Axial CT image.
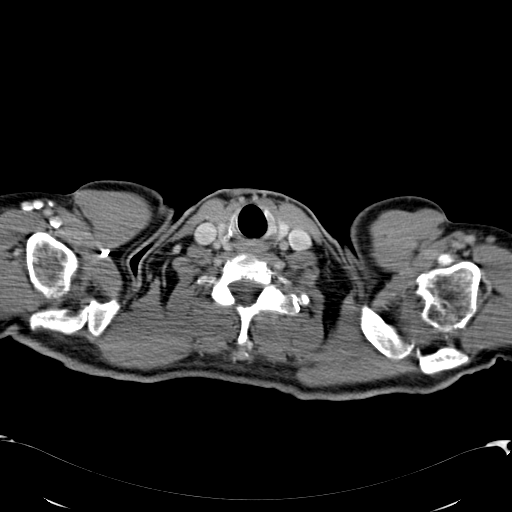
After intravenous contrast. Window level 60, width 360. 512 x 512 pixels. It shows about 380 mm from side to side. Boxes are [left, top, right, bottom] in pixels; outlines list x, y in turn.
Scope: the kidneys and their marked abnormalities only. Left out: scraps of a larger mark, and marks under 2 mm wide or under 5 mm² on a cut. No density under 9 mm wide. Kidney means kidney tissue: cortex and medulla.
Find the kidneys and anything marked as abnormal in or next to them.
No kidney is on this slice, which lies about 27 cm above the level of the kidneys.